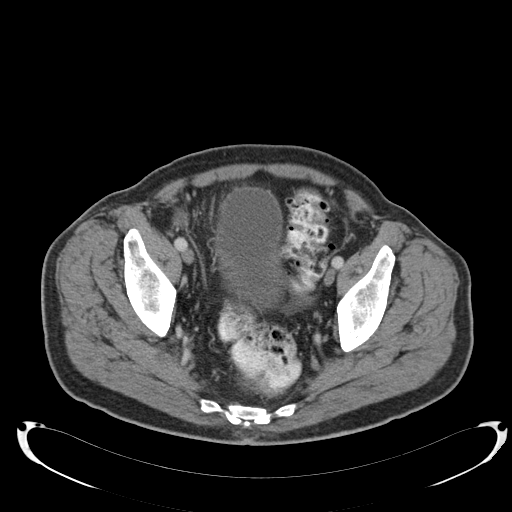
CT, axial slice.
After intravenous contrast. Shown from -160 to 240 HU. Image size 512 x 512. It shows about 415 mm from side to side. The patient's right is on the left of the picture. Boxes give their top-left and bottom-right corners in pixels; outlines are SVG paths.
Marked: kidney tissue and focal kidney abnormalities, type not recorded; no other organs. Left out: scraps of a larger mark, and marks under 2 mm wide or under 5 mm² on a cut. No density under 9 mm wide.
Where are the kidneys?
No kidney is on this slice, which lies roughly 12 cm below the level of the kidneys.
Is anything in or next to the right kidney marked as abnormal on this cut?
No.
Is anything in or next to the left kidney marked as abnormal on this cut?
No.